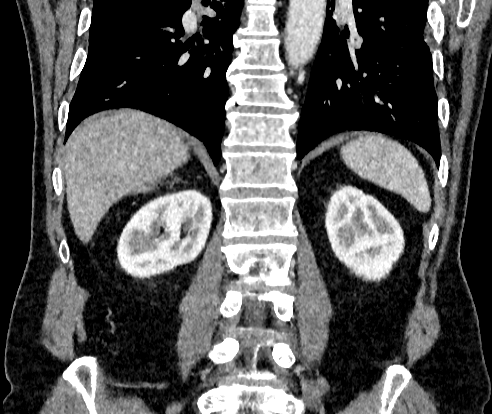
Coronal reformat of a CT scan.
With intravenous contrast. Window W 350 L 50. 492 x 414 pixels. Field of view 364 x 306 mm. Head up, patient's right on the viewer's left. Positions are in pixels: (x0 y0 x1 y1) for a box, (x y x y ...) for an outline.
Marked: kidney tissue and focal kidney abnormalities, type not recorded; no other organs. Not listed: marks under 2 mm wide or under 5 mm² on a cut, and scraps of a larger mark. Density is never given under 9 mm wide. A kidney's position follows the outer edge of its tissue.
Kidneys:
The right renal parenchyma is at (116 187 214 281). Left kidney (324 183 406 283).
Mass next to the right kidney, at (139 187 152 194); only its edge is cut here; probably adrenal.
No focal abnormality is marked in the left kidney on this image.